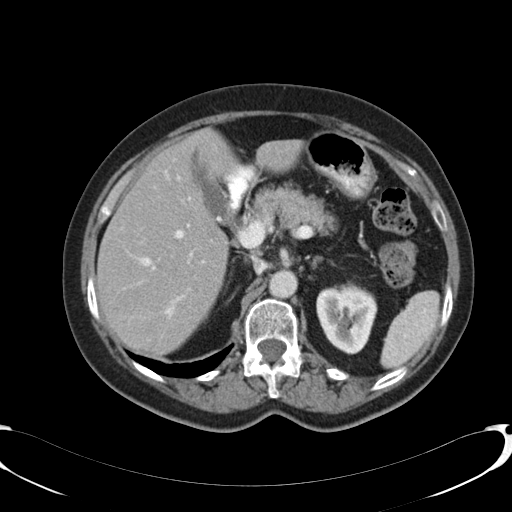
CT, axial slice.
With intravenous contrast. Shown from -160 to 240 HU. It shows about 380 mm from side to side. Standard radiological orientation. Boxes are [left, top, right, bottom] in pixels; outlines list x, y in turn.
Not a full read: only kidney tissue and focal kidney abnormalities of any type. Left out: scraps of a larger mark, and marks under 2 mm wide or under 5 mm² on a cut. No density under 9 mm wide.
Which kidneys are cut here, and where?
No right kidney on this image. Left kidney tissue: outline [344, 286, 354, 286, 361, 288, 362, 290, 371, 294, 372, 297, 375, 299, 376, 303, 376, 315, 375, 319, 373, 320, 371, 333, 369, 334, 368, 341, 366, 342, 364, 348, 360, 352, 355, 354, 349, 354, 344, 352, 343, 350, 338, 349, 336, 346, 334, 346, 327, 340, 325, 332, 322, 329, 321, 323, 319, 322, 316, 309, 318, 296, 322, 291, 328, 290, 329, 288, 337, 288, 338, 290, 340, 290].
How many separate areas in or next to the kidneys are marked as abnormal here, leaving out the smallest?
None.
No focal abnormality is marked in the left kidney on this image.